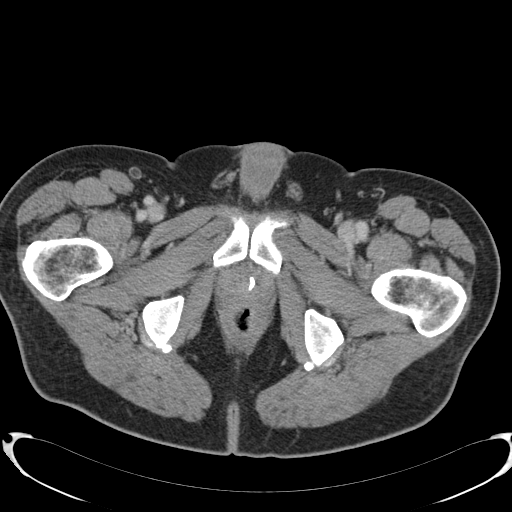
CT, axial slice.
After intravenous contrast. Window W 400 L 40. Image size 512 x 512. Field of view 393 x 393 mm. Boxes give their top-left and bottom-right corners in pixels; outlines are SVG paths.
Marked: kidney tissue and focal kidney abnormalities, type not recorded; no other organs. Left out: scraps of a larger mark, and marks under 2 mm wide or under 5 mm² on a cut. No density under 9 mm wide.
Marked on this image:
The slice lies below the level of the kidneys, by about 21 cm; no kidney tissue is cut.